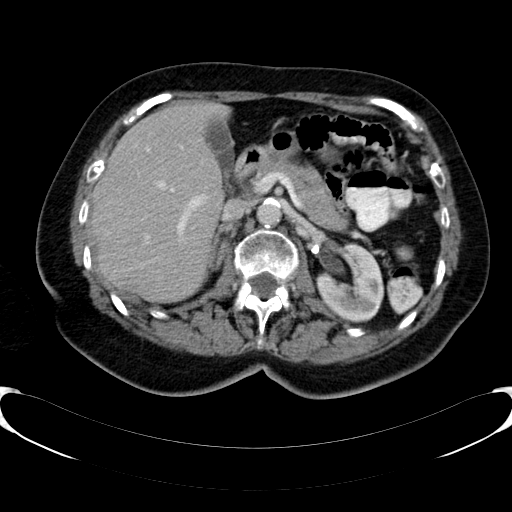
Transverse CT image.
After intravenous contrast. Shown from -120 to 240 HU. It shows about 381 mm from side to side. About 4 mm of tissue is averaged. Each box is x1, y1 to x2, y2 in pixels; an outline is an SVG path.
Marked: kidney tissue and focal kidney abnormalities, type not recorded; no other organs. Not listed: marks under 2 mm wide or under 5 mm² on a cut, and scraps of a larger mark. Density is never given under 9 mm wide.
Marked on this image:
No right kidney on this image. The left renal parenchyma is at x1=315 y1=242 x2=386 y2=323, at the level of its mid portion.
No focal abnormality is marked in the left kidney on this image.